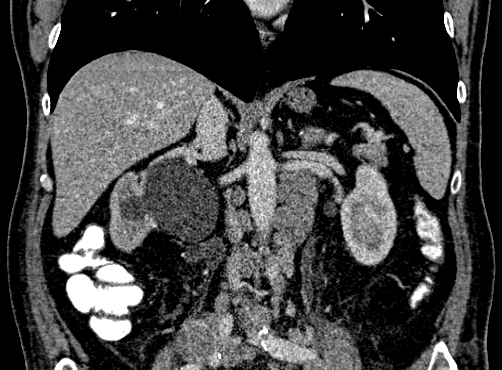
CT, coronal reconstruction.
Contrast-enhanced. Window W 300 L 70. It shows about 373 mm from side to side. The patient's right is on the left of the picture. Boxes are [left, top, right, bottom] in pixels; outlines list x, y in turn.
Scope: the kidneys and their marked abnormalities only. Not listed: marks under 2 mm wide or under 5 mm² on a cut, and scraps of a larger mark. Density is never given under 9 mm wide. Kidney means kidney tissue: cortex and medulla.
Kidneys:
Right kidney [108, 170, 155, 253]. Left kidney tissue: [340, 164, 399, 267].
No focal lesion is recorded in either kidney on this cut.